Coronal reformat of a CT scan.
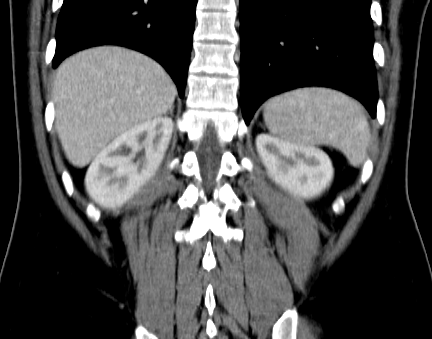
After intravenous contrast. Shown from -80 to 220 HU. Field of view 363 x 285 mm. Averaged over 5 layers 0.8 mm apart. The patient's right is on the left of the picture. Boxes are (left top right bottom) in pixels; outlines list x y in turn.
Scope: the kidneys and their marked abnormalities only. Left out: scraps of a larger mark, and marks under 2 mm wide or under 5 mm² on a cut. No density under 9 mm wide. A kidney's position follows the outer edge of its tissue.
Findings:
Right kidney tissue: (83 116 174 216). Left kidney tissue: (254 132 335 204).
No focal abnormality is marked in either kidney on this image.